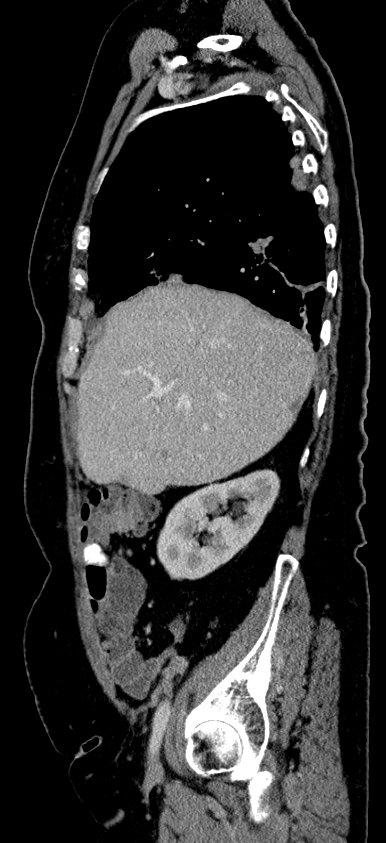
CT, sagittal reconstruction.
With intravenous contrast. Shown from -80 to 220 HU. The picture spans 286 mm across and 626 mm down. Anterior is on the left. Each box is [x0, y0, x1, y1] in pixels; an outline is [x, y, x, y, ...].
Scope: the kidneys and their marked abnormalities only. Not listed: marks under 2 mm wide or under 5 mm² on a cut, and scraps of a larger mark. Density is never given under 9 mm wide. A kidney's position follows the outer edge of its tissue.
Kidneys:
The right renal parenchyma is at [156, 468, 282, 581].
No focal abnormality is marked in the right kidney on this image.